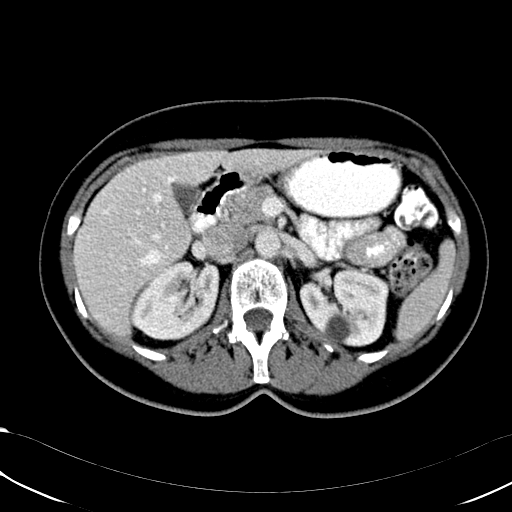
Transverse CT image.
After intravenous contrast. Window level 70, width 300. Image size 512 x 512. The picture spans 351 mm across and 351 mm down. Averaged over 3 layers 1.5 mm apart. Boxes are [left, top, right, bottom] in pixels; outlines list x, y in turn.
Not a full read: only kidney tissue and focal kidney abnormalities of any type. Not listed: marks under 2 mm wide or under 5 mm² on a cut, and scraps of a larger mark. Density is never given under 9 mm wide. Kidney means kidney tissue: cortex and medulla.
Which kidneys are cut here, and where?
Right kidney tissue: outline [178, 263, 188, 263, 193, 265, 194, 269, 197, 271, 195, 274, 197, 275, 198, 275, 200, 271, 206, 266, 213, 265, 217, 268, 217, 272, 219, 273, 219, 286, 217, 287, 216, 303, 214, 304, 214, 309, 210, 318, 193, 333, 186, 335, 185, 337, 180, 338, 179, 340, 156, 340, 155, 338, 149, 337, 148, 335, 144, 334, 139, 328, 136, 327, 133, 321, 134, 308, 136, 307, 137, 300, 139, 299, 141, 293, 149, 286, 149, 284, 163, 271, 167, 270, 172, 265]. Left kidney tissue: outline [347, 270, 360, 271, 372, 275, 386, 283, 388, 287, 388, 295, 386, 301, 386, 317, 382, 333, 378, 340, 374, 343, 362, 347, 354, 347, 343, 343, 351, 333, 350, 324, 345, 316, 336, 313, 331, 315, 328, 318, 326, 329, 324, 332, 308, 317, 300, 300, 299, 291, 301, 286, 306, 283, 311, 283, 316, 285, 330, 304, 340, 310, 342, 307, 341, 304, 335, 297, 334, 278, 335, 275, 339, 272].
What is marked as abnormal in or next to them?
- 20 x 18 mm focal lesion of the left kidney, posteromedial part, at [324, 312, 352, 343]; about 15 HU inside, lower than the kidney tissue beside it (about 150 HU).
No focal abnormality is marked in the right kidney on this image.